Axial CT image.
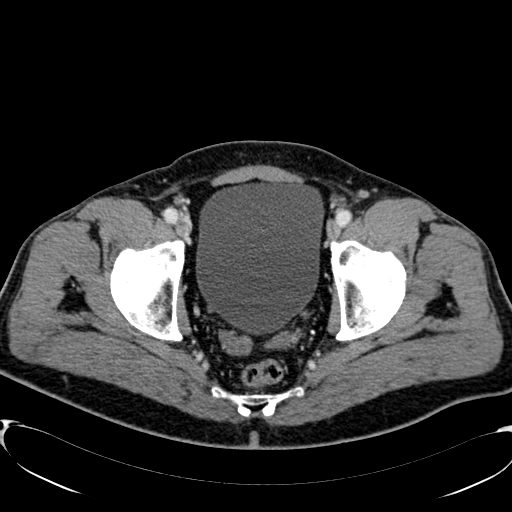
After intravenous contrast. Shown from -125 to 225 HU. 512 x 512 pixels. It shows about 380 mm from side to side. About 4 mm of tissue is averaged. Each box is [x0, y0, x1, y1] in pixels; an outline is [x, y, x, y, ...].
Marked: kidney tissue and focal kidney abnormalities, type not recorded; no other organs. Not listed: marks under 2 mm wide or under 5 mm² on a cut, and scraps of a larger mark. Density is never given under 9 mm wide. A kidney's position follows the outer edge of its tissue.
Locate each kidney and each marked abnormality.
The slice lies below the level of the kidney, by roughly 16 cm; no kidney tissue is cut.